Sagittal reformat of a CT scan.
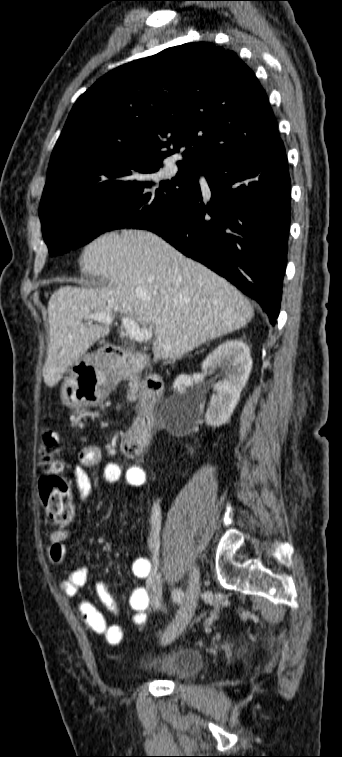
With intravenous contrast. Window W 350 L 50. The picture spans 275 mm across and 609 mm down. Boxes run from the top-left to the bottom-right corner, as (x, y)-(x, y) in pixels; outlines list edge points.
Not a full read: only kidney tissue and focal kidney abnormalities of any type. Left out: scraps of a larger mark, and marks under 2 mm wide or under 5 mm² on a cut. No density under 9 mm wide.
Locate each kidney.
The right renal parenchyma is at (199, 336)-(254, 431).
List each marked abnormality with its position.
None to list on this cut.